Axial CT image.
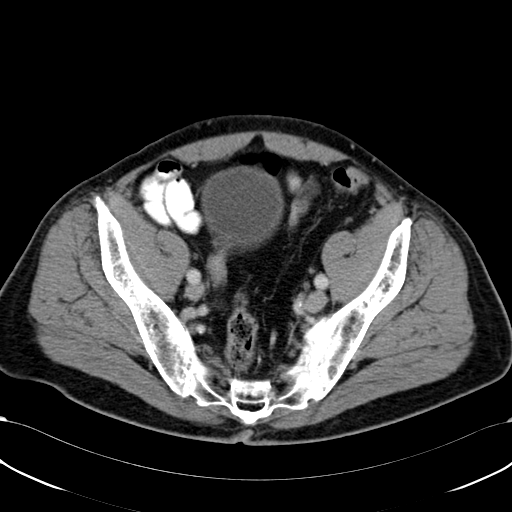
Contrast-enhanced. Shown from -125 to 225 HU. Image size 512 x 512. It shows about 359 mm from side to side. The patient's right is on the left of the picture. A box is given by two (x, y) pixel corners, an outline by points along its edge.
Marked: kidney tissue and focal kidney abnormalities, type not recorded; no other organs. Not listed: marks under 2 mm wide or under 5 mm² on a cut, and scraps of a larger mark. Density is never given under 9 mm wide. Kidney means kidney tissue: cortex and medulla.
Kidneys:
The slice lies below the level of the kidneys, by roughly 9 cm; no kidney tissue is cut.